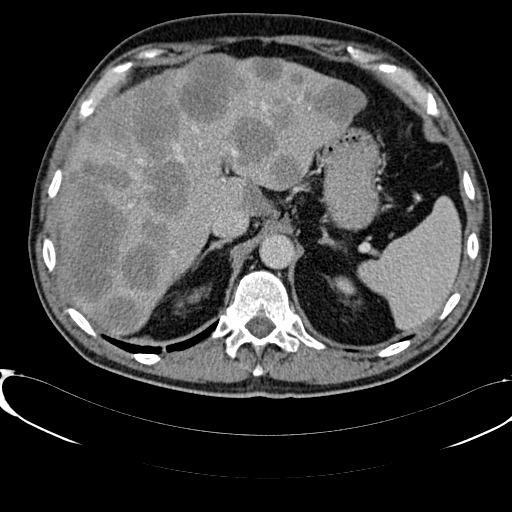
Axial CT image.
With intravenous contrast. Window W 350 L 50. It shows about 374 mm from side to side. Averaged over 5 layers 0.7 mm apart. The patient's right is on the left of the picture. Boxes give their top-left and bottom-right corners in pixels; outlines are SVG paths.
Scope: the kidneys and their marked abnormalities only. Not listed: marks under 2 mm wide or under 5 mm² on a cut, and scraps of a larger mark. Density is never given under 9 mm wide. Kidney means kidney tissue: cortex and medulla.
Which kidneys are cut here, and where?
Right kidney tissue: in two parts, x1=176 y1=298 x2=187 y2=309 and x1=186 y1=288 x2=202 y2=303. Left kidney tissue: x1=333 y1=277 x2=355 y2=296.
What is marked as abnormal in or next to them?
No focal abnormality is marked in either kidney on this image.